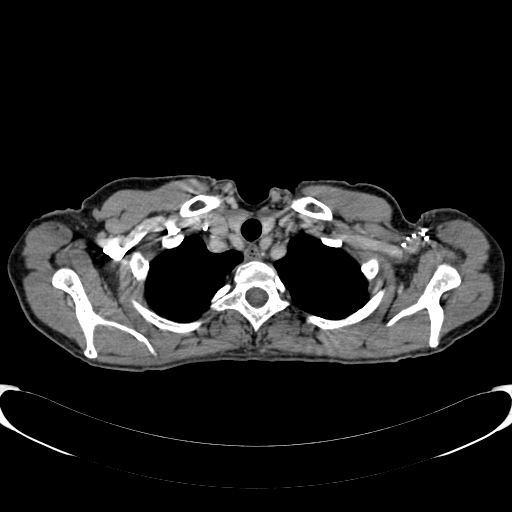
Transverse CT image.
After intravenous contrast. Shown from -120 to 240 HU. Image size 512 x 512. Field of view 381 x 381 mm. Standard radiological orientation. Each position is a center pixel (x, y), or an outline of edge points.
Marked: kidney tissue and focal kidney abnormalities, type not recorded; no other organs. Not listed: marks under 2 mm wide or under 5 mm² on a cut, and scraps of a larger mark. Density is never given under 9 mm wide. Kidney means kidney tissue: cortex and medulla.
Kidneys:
The slice lies above the level of the kidneys, by roughly 23 cm; no kidney tissue is cut.